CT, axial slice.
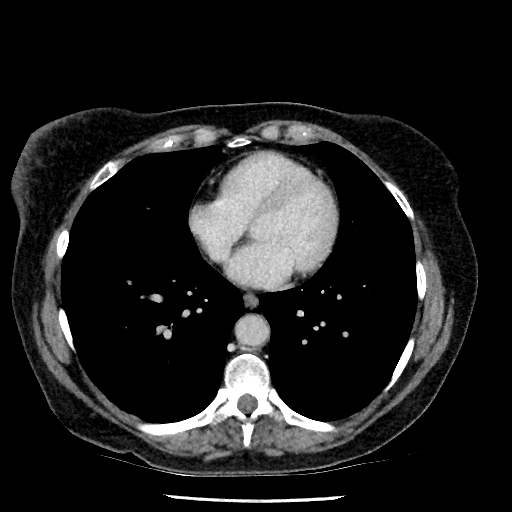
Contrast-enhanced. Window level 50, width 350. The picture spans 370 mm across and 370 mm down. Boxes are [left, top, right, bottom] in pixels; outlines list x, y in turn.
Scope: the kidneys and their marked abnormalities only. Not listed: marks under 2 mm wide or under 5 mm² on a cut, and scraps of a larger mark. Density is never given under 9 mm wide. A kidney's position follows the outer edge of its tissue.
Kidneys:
This slice is roughly 10 cm above the level of the kidneys and shows no kidney.